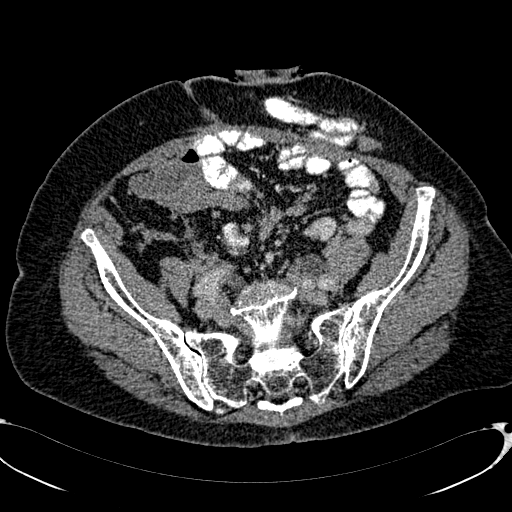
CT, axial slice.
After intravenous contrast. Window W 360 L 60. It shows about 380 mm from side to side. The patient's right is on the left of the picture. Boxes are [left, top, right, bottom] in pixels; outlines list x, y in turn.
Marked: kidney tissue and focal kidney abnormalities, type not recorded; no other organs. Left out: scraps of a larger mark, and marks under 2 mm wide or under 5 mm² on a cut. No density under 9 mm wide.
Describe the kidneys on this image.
This slice is roughly 5 cm below the level of the kidneys and shows no kidney.